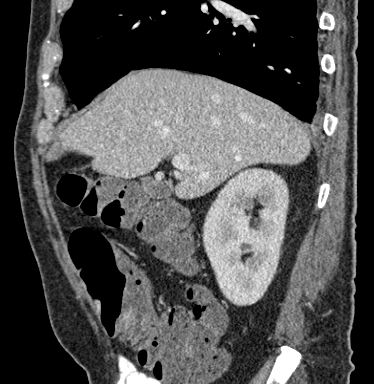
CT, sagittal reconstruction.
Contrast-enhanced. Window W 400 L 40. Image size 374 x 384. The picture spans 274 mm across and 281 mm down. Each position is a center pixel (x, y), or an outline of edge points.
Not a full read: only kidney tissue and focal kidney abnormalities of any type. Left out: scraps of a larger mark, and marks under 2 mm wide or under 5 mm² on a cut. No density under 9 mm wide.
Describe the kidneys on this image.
Right kidney tissue: outline (251, 168) (267, 169) (278, 174) (288, 187) (289, 201) (286, 212) (285, 233) (282, 238) (281, 244) (280, 261) (276, 268) (273, 280) (258, 301) (252, 305) (239, 305) (230, 301) (223, 294) (219, 286) (205, 246) (204, 223) (207, 219) (207, 215) (210, 209) (216, 201) (222, 188) (234, 177) (245, 170).